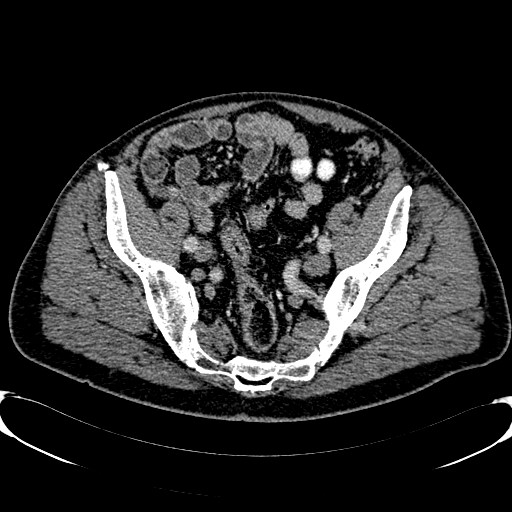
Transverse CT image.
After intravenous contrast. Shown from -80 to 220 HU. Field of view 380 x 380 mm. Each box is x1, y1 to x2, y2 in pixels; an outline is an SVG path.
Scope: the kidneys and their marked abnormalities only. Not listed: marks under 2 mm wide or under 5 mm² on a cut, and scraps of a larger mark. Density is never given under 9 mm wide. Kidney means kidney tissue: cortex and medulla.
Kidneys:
No kidney is on this slice, which lies roughly 9 cm below the level of the kidneys.